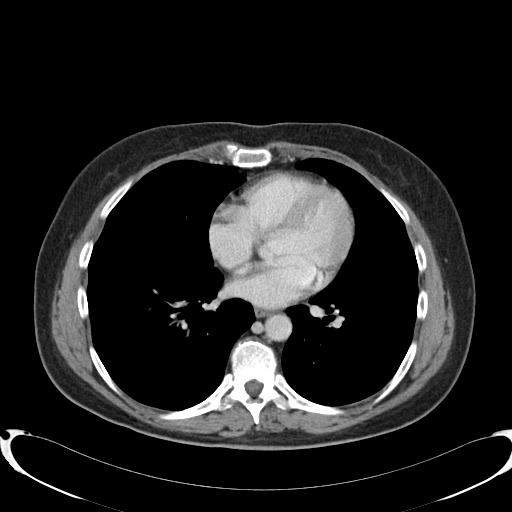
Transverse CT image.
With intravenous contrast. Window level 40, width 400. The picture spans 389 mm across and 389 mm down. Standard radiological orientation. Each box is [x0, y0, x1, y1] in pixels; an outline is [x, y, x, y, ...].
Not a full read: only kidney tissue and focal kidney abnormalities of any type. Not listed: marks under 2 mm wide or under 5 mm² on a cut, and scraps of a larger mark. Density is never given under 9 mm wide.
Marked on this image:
This slice is about 9 cm above the level of the kidneys and shows no kidney.